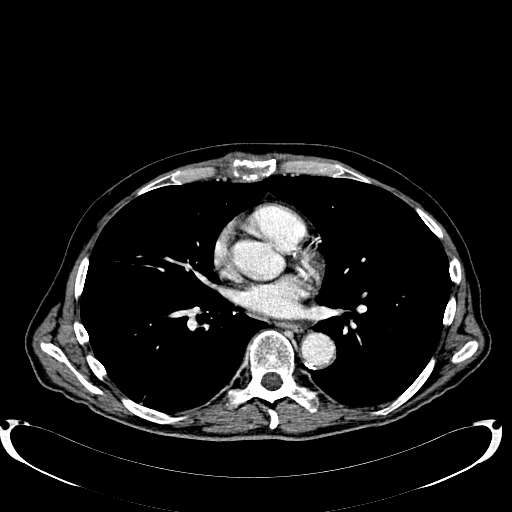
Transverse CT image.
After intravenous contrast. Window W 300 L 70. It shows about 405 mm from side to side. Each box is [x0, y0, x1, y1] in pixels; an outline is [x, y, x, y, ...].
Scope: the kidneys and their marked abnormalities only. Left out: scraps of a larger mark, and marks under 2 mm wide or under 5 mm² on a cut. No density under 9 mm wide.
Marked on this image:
No kidney is on this slice, which lies about 14 cm above the level of the kidney.